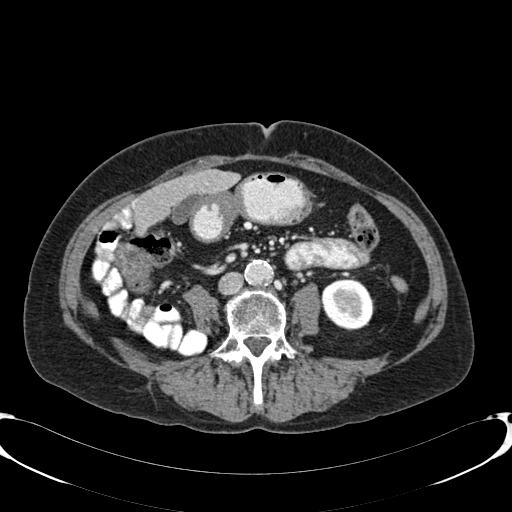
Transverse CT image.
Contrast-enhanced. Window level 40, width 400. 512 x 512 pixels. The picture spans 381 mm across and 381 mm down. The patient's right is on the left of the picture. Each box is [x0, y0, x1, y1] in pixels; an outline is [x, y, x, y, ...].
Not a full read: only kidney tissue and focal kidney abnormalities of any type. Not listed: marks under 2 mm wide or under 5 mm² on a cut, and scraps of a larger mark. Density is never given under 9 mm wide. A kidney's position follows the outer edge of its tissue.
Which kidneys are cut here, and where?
No right kidney on this image. Left kidney [321, 278, 374, 331], cut through its lower third.
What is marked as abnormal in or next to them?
No focal abnormality is recorded in the left kidney on this cut.